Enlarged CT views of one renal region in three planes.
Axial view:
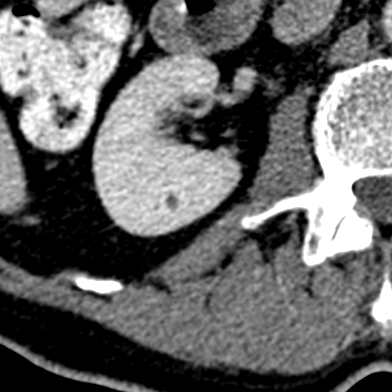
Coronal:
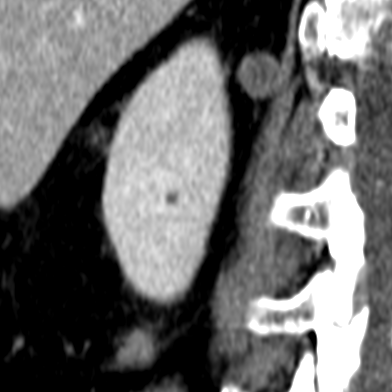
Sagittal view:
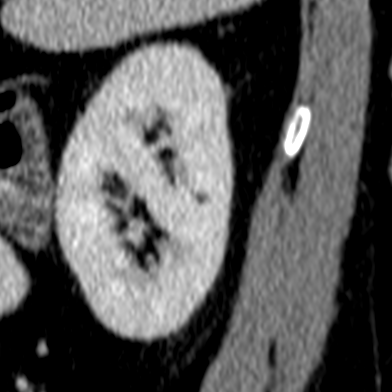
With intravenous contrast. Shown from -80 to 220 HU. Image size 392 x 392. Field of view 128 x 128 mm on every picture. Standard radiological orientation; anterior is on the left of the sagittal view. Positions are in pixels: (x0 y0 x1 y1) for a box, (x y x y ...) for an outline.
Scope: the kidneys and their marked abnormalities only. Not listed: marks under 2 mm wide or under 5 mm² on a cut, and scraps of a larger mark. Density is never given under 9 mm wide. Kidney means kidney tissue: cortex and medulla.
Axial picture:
Right kidney tissue: (88 51 241 240), at the level of its mid portion.
Focal abnormality of the right kidney, at (163 194 179 211); under 5 mm on this cut.
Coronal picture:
Right kidney (100 45 231 301).
- Focal abnormality of the right kidney, mid portion, 6 by 4 mm, at (164 188 179 209).
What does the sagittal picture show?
Right kidney tissue: (51 43 235 346).
- Focal abnormality of the right kidney, posterior mid portion, 5 by 4 mm, at (193 188 211 208).
The focal abnormality at (163 194 179 211) (axial), (164 188 179 209) (coronal) and (193 188 211 208) (sagittal) is one and the same: right kidney, posterior mid portion, under 5 mm on the axial cut.